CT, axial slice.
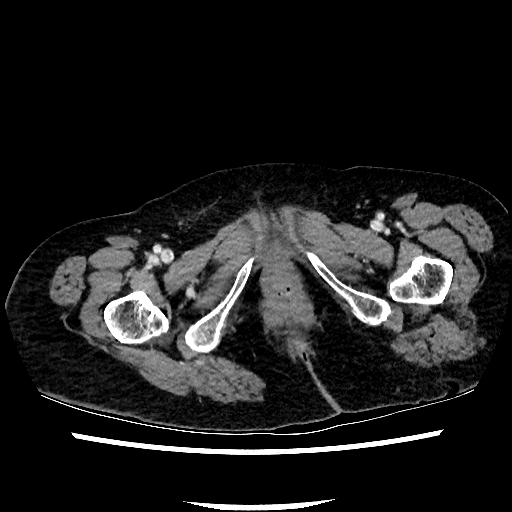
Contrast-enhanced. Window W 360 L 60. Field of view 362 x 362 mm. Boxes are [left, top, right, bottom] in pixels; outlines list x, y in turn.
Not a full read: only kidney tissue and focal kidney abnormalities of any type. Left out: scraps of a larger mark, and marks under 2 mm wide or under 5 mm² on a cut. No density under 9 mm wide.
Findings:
The slice lies below the level of the kidneys, by roughly 20 cm; no kidney tissue is cut.